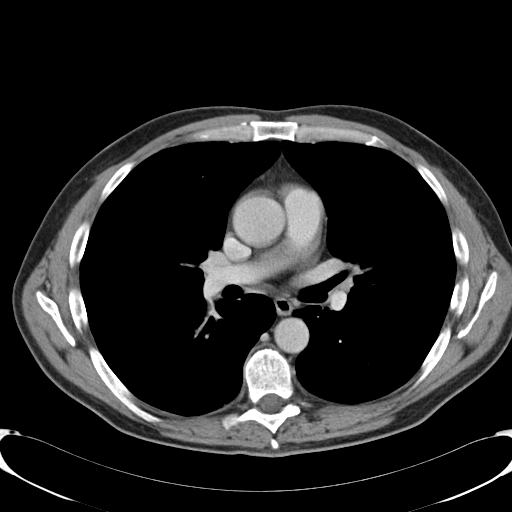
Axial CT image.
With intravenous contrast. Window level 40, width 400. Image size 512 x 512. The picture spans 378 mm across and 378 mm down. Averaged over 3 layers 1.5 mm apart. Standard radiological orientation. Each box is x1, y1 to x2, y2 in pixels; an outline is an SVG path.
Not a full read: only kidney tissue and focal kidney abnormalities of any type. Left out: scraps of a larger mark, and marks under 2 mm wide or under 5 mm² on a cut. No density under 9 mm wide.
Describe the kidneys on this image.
This slice is about 15 cm above the level of the kidney and shows no kidney.